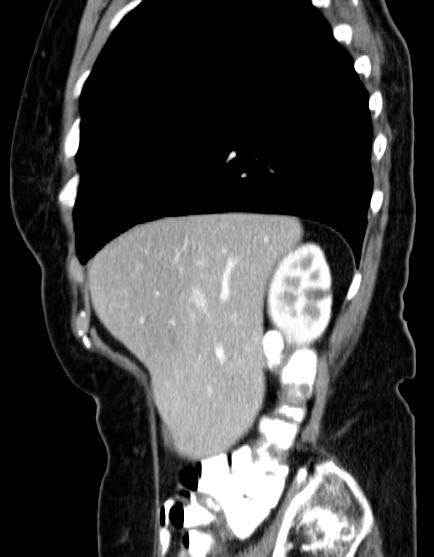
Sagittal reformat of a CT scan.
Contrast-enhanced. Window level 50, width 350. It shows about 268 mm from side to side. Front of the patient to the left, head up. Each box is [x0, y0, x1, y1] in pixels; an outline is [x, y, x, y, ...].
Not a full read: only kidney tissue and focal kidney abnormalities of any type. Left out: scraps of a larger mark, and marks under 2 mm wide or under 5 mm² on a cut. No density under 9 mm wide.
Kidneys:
Right kidney tissue: outline [305, 245, 315, 245, 320, 248, 324, 254, 330, 270, 331, 288, 329, 290, 319, 288, 316, 291, 315, 295, 319, 299, 323, 299, 330, 295, 332, 303, 329, 325, 319, 338, 304, 349, 301, 349, 285, 335, 282, 335, 277, 330, 277, 327, 273, 322, 269, 311, 269, 291, 274, 274, 280, 262, 288, 254].
1.0 x 0.8 cm focal lesion of the right kidney, posterior interpolar region, at [313, 286, 331, 301].